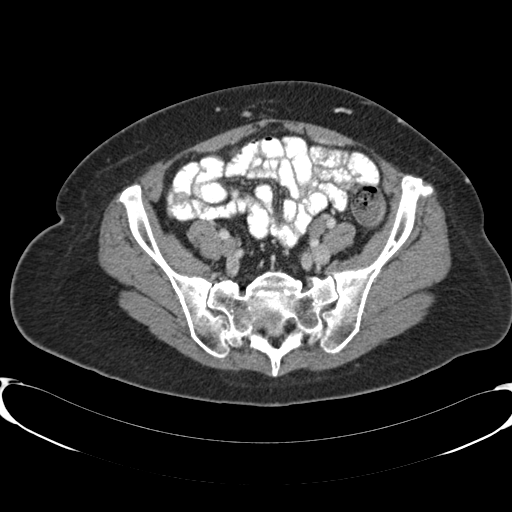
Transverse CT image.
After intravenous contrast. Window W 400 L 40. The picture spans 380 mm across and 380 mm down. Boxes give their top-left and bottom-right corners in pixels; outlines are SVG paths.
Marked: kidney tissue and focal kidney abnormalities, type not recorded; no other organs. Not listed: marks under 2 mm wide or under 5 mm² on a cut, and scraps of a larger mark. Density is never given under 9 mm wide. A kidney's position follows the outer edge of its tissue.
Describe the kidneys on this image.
The slice lies below the level of the kidneys, by roughly 8 cm; no kidney tissue is cut.